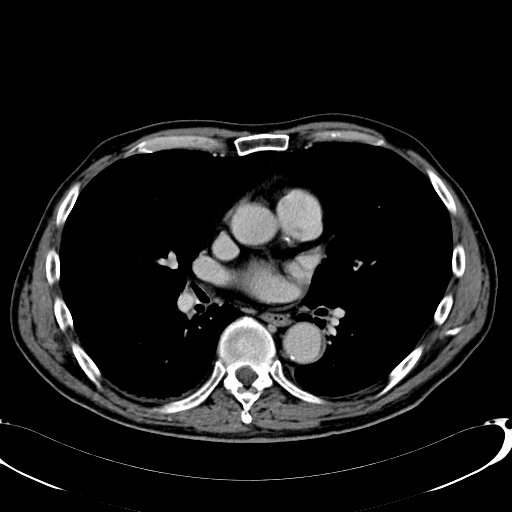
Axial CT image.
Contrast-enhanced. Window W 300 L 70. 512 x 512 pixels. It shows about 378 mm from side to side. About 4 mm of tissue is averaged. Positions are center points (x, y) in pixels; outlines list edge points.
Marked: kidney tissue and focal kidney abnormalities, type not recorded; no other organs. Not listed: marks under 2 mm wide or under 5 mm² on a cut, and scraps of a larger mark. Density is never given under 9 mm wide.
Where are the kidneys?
The slice lies above the level of the kidneys, by roughly 15 cm; no kidney tissue is cut.
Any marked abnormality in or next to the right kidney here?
No.
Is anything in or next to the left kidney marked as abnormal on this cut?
No.